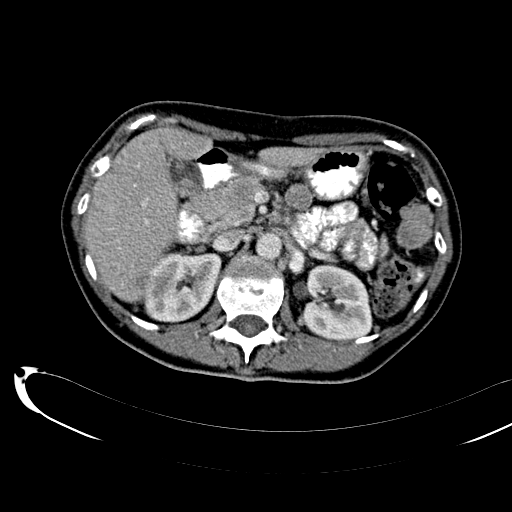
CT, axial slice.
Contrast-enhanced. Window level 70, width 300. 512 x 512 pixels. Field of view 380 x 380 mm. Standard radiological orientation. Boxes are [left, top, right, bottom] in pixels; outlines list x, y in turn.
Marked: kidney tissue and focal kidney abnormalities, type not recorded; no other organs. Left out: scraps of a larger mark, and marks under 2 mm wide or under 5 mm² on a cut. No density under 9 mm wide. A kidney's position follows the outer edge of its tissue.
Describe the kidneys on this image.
Right kidney tissue: outline [168, 253, 179, 253, 182, 256, 217, 255, 221, 259, 221, 265, 220, 269, 218, 270, 216, 283, 214, 284, 212, 295, 210, 296, 206, 305, 193, 317, 178, 322, 157, 321, 155, 319, 152, 319, 147, 314, 146, 308, 144, 307, 143, 291, 144, 289, 151, 288, 144, 288, 143, 282, 152, 284, 152, 286, 155, 288, 153, 290, 154, 291, 172, 289, 166, 285, 170, 280, 167, 277, 169, 276, 168, 276, 151, 276, 150, 276, 153, 279, 143, 280, 146, 277, 147, 272, 163, 256, 167, 255]. Left kidney [302, 263, 374, 342].
1.9 x 1.4 cm lesion of the right kidney, lateral part, at [146, 275, 173, 292]; attenuation near 75 HU, darker than the nearby kidney tissue (about 115 HU).
No focal abnormality is marked in the left kidney on this image.